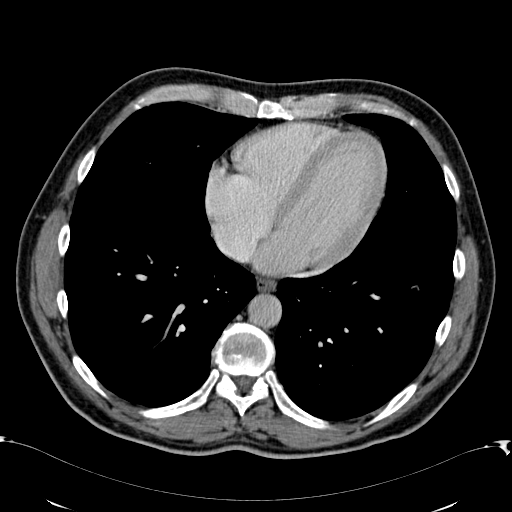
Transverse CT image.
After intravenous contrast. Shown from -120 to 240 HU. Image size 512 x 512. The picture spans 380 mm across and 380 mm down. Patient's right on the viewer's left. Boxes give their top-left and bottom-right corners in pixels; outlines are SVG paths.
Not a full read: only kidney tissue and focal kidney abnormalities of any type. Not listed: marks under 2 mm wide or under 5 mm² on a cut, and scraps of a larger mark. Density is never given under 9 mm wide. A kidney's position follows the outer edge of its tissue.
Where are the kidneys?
This slice is roughly 6 cm above the level of the kidneys and shows no kidney.
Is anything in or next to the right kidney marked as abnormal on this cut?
No.
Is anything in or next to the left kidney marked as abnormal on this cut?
No.